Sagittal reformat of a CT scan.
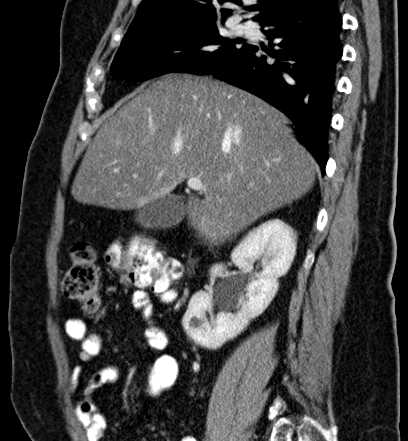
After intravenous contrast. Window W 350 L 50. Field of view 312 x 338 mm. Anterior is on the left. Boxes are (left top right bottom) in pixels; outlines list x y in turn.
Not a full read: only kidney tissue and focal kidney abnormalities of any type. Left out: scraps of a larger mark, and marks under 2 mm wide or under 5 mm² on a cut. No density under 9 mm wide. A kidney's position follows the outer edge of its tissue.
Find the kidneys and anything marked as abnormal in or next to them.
Right kidney tissue: in two parts, outline (271 220 279 220 283 222 289 226 296 235 296 253 289 268 280 278 274 296 262 313 257 317 250 319 236 336 229 339 219 347 215 349 207 349 197 345 186 334 183 326 183 317 188 309 189 302 193 296 199 291 206 291 210 293 212 302 203 317 203 320 209 324 211 323 218 316 218 313 234 313 236 315 243 307 244 296 247 293 248 288 252 282 252 275 262 269 262 264 259 262 254 262 246 269 241 269 234 263 234 250 249 233) and (209 263 226 277).
- Focal abnormality of the right kidney, anterior lower third, 1.0 x 0.9 cm, at (188 316 203 329).